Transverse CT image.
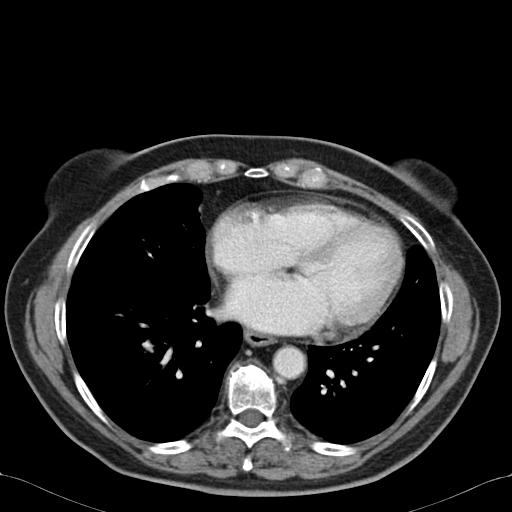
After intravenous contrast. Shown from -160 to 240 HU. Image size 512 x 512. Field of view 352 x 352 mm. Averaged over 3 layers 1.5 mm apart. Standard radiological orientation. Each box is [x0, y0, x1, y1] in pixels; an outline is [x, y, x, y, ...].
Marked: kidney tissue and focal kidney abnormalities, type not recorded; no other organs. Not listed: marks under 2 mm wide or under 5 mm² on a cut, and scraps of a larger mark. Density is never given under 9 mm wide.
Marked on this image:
This slice is about 9 cm above the level of the kidney and shows no kidney.